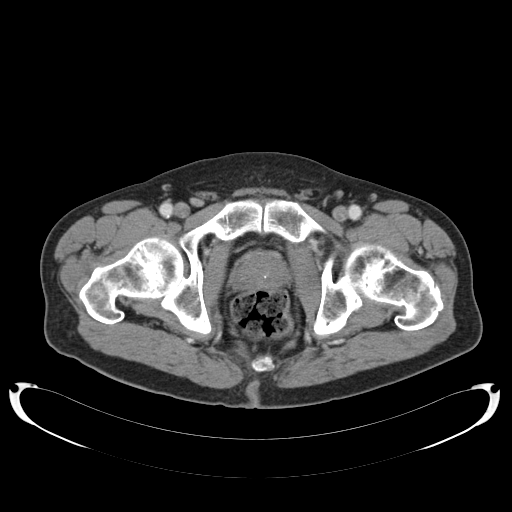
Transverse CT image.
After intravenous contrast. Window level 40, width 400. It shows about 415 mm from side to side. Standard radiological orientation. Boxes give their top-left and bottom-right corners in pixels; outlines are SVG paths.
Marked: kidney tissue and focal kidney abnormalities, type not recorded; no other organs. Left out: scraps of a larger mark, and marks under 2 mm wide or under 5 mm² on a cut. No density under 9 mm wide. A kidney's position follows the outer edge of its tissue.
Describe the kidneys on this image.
This slice is roughly 20 cm below the level of the kidneys and shows no kidney.